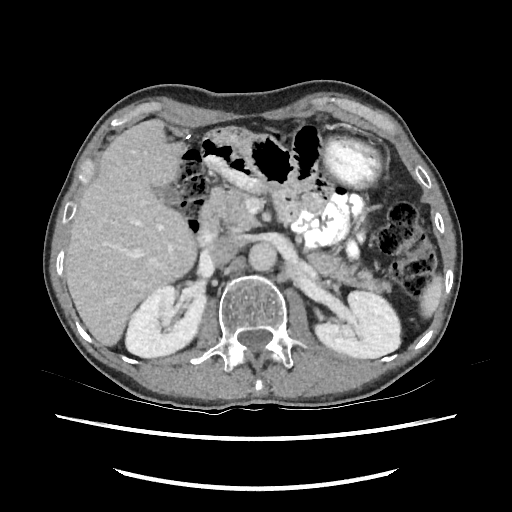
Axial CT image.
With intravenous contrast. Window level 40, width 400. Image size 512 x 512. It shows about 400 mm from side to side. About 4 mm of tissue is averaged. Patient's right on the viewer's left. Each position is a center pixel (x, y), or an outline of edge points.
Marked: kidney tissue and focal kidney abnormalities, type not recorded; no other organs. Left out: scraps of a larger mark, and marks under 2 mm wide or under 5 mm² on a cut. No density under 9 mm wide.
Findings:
Right kidney tissue: outline (166, 287) (172, 287) (174, 289) (176, 299) (168, 312) (160, 313) (155, 316) (152, 327) (155, 330) (162, 333) (170, 333) (176, 327) (177, 324) (185, 318) (187, 315) (187, 310) (191, 306) (192, 300) (195, 297) (203, 296) (205, 298) (205, 304) (198, 321) (198, 326) (194, 339) (179, 350) (176, 350) (167, 356) (161, 356) (157, 358) (142, 358) (134, 355) (127, 350) (126, 345) (126, 337) (129, 324) (141, 306) (148, 299) (151, 298) (157, 291) (164, 289), at the level of its middle third. Left kidney tissue: outline (353, 291) (375, 293) (376, 295) (378, 295) (376, 296) (376, 297) (385, 301) (392, 309) (400, 326) (400, 345) (396, 347) (393, 351) (378, 358) (372, 359) (350, 357) (327, 345) (319, 338) (316, 332) (317, 325) (321, 326) (326, 324) (330, 324) (336, 328) (338, 327) (340, 329) (348, 326) (353, 330) (355, 338) (358, 334) (358, 323) (351, 313) (348, 302) (348, 296) (350, 294) (351, 297) (352, 295) (351, 292), at the level of its middle third.
No focal abnormality is marked in either kidney on this image.